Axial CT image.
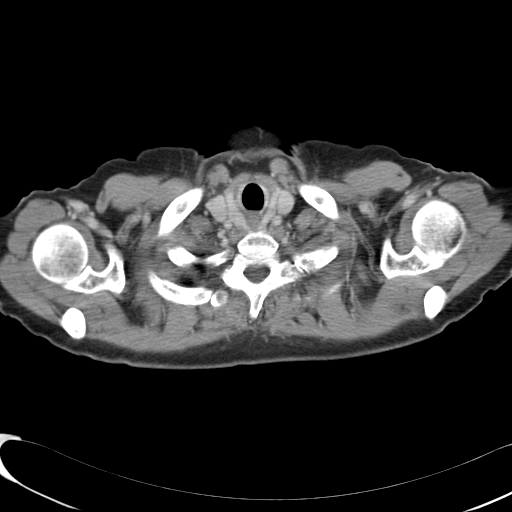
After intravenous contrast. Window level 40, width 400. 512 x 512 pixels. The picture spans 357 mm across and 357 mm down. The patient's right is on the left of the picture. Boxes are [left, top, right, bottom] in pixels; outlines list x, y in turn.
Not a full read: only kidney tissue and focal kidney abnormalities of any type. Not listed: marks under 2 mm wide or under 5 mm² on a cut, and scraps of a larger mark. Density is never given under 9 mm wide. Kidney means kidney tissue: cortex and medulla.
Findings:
The slice lies above the level of the kidneys, by about 26 cm; no kidney tissue is cut.